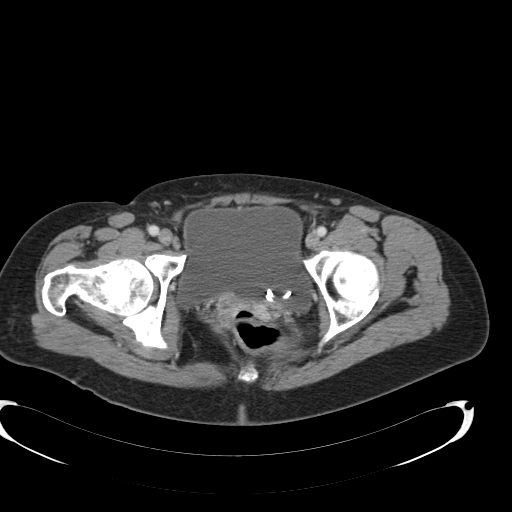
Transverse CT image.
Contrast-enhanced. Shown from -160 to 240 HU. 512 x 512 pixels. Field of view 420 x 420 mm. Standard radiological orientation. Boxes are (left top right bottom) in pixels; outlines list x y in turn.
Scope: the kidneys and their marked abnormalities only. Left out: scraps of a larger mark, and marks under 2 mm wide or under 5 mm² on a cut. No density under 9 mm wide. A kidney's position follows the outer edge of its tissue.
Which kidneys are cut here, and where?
The slice lies below the level of the kidneys, by roughly 18 cm; no kidney tissue is cut.
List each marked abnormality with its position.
None.